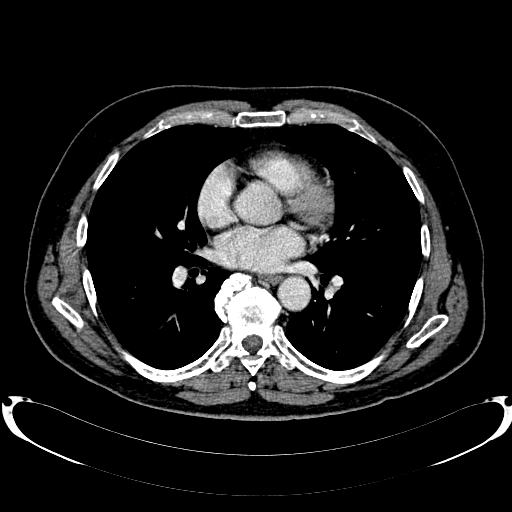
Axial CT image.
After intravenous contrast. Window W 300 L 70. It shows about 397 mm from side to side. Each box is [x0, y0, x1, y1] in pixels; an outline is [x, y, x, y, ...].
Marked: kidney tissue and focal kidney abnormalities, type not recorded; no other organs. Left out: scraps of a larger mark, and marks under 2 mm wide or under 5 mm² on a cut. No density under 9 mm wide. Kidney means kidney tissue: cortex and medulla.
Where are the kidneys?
The slice lies above the level of the kidneys, by roughly 13 cm; no kidney tissue is cut.
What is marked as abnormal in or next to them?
None.